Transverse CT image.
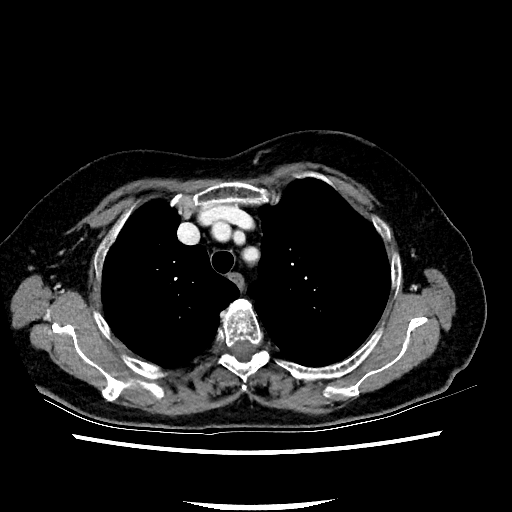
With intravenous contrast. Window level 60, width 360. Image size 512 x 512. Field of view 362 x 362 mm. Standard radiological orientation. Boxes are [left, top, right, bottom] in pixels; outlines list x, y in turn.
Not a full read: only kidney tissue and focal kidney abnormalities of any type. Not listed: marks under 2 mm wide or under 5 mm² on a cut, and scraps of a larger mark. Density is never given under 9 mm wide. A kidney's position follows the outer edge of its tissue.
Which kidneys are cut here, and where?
This slice is about 21 cm above the level of the kidneys and shows no kidney.
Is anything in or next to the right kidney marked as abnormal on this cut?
No.
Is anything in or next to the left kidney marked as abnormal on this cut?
No.